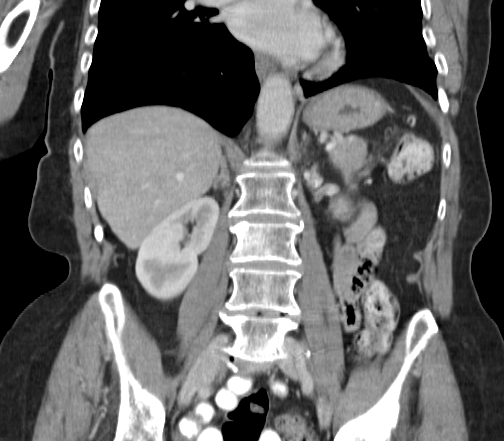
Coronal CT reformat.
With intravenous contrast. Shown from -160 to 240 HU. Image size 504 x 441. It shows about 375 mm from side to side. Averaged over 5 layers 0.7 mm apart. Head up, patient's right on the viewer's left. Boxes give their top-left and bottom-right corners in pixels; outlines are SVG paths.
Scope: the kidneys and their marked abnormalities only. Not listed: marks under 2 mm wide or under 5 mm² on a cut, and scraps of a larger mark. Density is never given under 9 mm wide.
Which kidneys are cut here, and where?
The right renal parenchyma is at x1=133 y1=195 x2=221 y2=301. Left kidney tissue: x1=330 y1=194 x2=352 y2=221.
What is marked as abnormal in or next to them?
No focal abnormality is marked in the left kidney on this image.